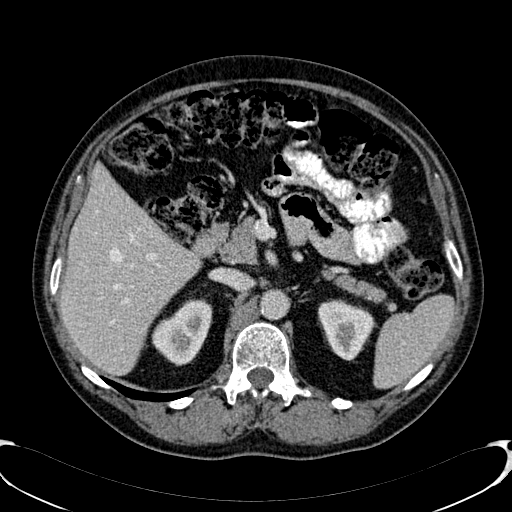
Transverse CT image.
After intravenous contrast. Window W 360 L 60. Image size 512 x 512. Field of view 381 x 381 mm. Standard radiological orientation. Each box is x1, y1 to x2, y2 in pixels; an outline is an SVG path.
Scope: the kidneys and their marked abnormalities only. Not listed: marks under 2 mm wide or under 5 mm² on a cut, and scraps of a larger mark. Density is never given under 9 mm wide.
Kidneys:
The right renal parenchyma is at x1=153 y1=299 x2=213 y2=366; the slice crosses its upper pole. Left kidney tissue: x1=316 y1=300 x2=376 y2=362, at the level of its upper pole.
No abnormality is recorded in either kidney on this cut.